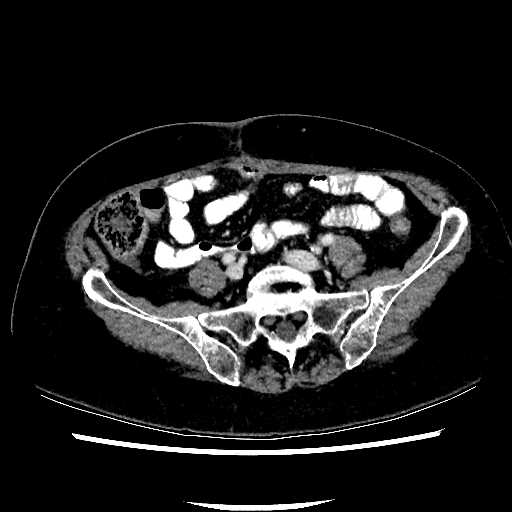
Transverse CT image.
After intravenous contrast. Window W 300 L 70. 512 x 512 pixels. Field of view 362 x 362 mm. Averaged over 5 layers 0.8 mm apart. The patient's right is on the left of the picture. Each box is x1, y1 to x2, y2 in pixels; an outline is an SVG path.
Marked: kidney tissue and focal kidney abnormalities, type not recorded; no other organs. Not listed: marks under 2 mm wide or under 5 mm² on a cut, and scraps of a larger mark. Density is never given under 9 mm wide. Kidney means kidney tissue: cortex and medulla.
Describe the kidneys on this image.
This slice is roughly 5 cm below the level of the kidneys and shows no kidney.